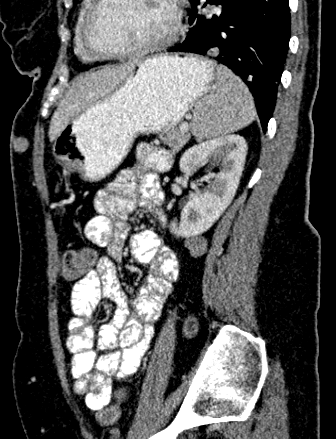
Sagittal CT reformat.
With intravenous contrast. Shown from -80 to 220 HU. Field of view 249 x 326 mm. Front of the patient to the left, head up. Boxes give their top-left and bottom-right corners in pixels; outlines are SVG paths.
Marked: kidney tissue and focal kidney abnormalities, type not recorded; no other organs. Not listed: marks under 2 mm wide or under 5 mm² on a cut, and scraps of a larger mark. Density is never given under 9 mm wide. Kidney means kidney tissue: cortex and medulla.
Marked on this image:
Left kidney tissue: x1=176 y1=133 x2=249 y2=241.
The left kidney shows no marked abnormality here.